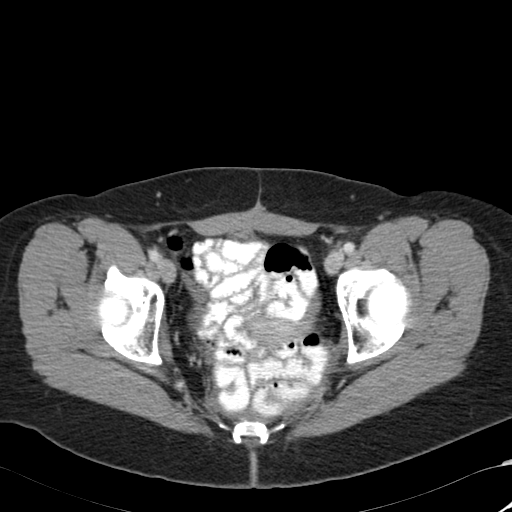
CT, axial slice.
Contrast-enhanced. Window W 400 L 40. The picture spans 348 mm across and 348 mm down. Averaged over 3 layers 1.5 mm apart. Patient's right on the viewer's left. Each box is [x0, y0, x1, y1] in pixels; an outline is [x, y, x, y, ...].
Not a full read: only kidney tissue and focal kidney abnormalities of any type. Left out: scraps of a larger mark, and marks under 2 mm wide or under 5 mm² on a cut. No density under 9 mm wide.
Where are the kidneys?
This slice is about 12 cm below the level of the kidneys and shows no kidney.
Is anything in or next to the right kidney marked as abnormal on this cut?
No.
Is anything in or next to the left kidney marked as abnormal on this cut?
No.